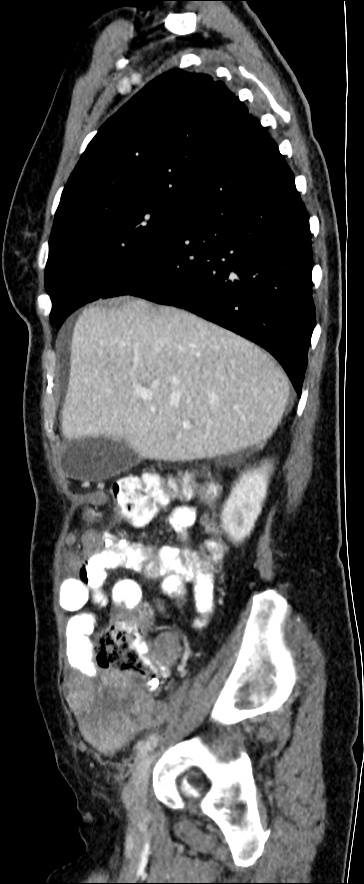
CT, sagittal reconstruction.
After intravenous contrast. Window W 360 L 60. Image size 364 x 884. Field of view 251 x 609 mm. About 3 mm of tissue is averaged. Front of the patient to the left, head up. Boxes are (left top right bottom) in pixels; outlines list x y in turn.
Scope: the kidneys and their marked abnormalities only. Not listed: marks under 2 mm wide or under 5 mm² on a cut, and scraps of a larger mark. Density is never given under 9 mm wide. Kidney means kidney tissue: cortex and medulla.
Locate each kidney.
Right kidney tissue: (219 465 270 541).
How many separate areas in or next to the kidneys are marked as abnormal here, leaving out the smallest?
None.
No focal abnormality is marked in the right kidney on this image.